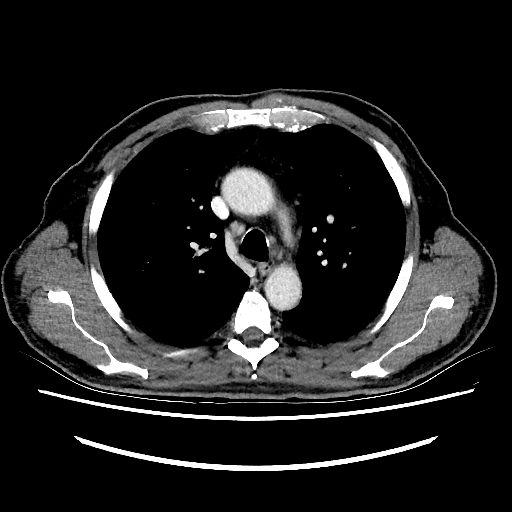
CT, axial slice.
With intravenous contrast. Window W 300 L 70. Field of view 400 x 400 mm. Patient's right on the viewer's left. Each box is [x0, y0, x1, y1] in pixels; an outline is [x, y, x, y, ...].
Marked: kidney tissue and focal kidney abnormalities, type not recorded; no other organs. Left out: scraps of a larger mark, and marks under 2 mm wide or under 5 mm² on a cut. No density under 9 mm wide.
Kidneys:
This slice is roughly 15 cm above the level of the kidneys and shows no kidney.